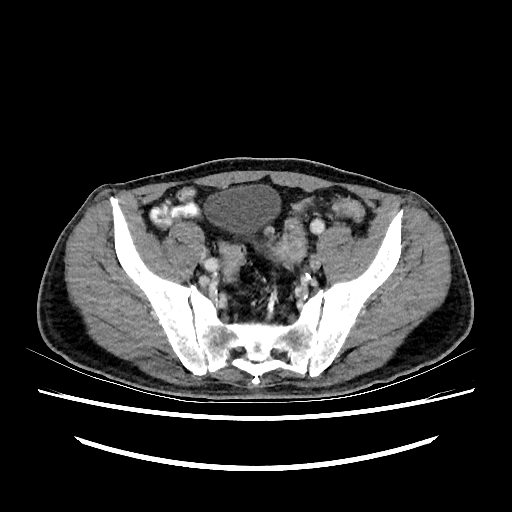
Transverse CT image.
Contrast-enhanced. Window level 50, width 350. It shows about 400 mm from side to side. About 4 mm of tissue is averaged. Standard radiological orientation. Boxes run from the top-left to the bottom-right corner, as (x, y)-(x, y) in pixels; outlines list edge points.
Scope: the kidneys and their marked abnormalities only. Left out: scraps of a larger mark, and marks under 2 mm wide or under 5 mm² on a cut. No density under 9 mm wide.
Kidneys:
No kidney is on this slice, which lies about 10 cm below the level of the kidneys.